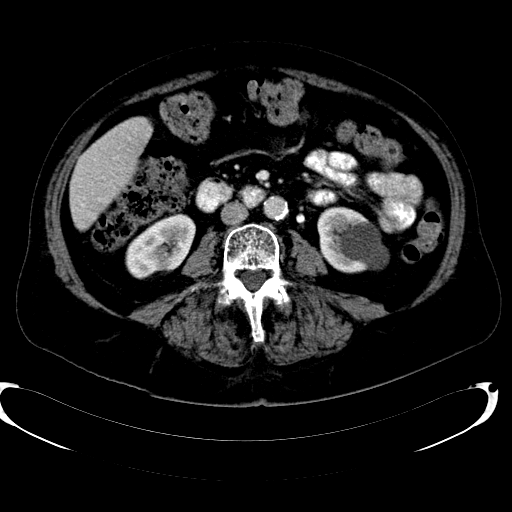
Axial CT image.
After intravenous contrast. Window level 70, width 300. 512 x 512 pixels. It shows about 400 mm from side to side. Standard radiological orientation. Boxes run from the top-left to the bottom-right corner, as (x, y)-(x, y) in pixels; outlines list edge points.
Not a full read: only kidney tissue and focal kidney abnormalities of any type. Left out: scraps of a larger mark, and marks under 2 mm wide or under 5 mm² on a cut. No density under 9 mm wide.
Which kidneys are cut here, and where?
Right kidney tissue: outline (175, 214) (188, 216) (196, 225) (196, 234) (193, 238) (187, 256) (180, 263) (178, 268) (174, 270) (160, 270) (156, 271) (150, 276) (147, 276) (146, 278) (137, 278) (129, 271) (127, 265) (127, 252) (129, 246) (131, 245) (134, 239) (140, 236) (152, 225) (158, 223) (161, 220) (167, 219) (170, 216) (174, 216), at the level of its lower pole. Left kidney tissue: outline (333, 207) (346, 207) (347, 209) (358, 212) (367, 221) (358, 222) (348, 227) (340, 234) (339, 249) (340, 252) (346, 258) (352, 261) (362, 262) (369, 270) (361, 272) (343, 272) (334, 268) (325, 260) (320, 248) (320, 235) (317, 229) (317, 224) (321, 214) (324, 211) (331, 209), cut through its lower pole.
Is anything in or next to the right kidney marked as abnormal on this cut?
None to list on this cut.
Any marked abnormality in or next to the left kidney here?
Yes. The left kidney has a lesion of 4.5 x 3.3 cm, lateral part, outline (357, 222) (368, 222) (376, 227) (380, 234) (381, 243) (387, 249) (389, 254) (389, 264) (385, 268) (380, 270) (369, 269) (363, 263) (358, 261) (351, 261) (345, 258) (340, 253) (340, 233) (347, 227); about 10 HU inside, close to water in density, lower than the kidney tissue beside it (about 100 HU).